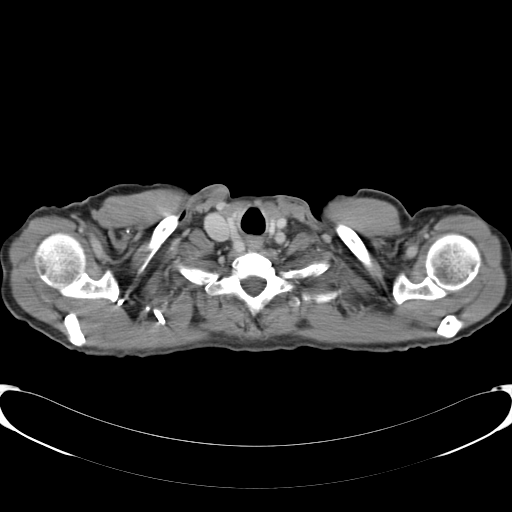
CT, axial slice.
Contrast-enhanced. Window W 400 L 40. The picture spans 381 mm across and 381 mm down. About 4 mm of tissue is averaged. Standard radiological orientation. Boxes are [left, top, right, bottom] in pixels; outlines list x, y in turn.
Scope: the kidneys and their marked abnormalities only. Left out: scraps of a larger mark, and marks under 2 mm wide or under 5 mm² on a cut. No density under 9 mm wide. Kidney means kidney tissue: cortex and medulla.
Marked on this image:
No kidney is on this slice, which lies about 24 cm above the level of the kidneys.